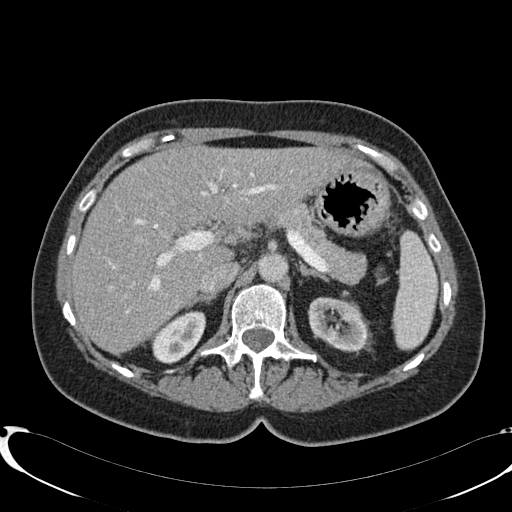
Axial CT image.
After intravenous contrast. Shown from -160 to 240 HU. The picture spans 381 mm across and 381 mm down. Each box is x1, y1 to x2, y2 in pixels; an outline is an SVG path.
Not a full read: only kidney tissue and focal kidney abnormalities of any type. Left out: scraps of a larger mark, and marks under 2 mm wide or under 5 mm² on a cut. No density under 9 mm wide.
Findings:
The right renal parenchyma is at x1=151 y1=311 x2=208 y2=365, at the level of its upper pole. Left kidney x1=306 y1=295 x2=369 y2=354.
No focal abnormality is marked in either kidney on this image.